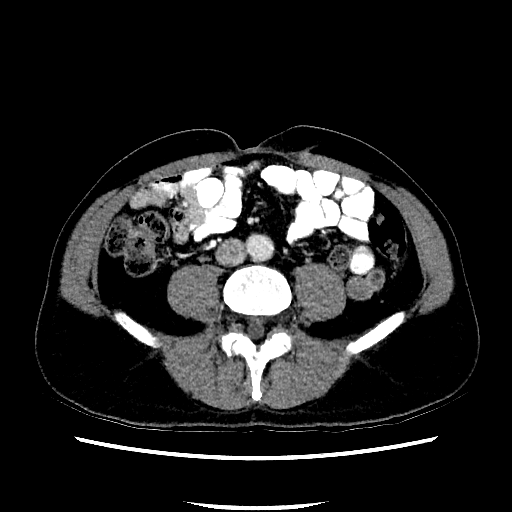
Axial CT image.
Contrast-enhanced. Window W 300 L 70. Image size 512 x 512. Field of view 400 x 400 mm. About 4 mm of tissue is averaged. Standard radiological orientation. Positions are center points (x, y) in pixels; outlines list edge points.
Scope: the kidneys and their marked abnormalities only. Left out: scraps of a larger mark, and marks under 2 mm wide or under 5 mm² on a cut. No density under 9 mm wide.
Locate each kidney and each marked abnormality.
The slice lies below the level of the kidneys, by roughly 4 cm; no kidney tissue is cut.